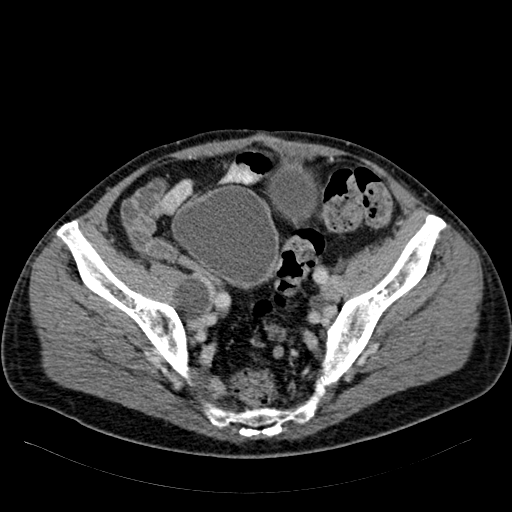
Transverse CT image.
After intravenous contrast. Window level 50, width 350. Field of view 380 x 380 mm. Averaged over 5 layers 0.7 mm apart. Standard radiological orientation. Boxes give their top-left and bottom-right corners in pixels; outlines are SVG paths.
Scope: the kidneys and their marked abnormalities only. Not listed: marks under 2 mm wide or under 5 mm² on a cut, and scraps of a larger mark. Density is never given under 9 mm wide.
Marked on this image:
This slice is about 9 cm below the level of the kidneys and shows no kidney.